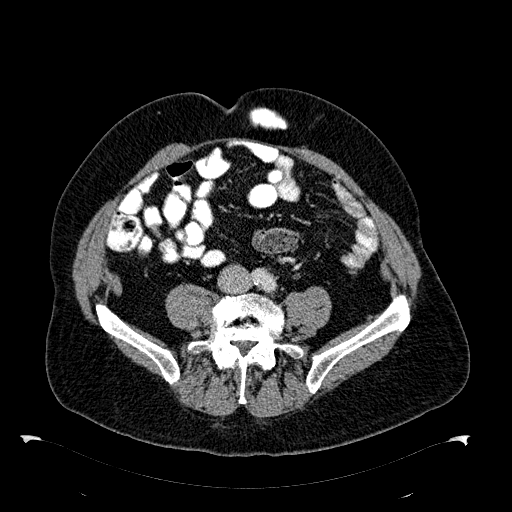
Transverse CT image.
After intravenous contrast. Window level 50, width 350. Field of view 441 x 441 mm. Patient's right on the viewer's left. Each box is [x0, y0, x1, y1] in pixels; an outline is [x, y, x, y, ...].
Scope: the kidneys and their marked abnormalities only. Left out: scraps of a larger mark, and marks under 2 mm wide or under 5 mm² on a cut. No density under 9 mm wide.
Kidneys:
No kidney is on this slice, which lies about 6 cm below the level of the kidneys.